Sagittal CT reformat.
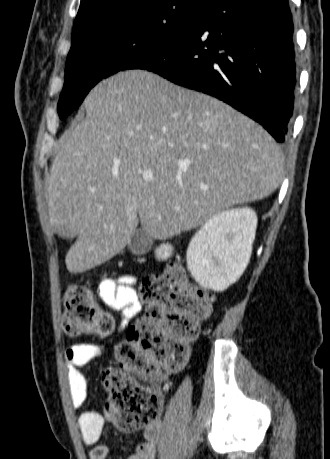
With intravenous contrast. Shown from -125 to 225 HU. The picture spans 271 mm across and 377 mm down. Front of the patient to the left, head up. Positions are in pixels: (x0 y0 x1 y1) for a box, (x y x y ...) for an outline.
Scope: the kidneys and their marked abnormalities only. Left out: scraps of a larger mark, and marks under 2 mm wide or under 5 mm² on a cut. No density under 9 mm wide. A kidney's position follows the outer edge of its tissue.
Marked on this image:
Right kidney tissue: outline (241 207 248 207 257 216 255 239 253 242 252 252 246 269 234 283 223 291 214 291 207 287 203 287 196 282 188 270 187 251 192 238 199 227 204 225 213 216 225 212 227 210 233 210).
The right kidney shows no marked focal abnormality here.